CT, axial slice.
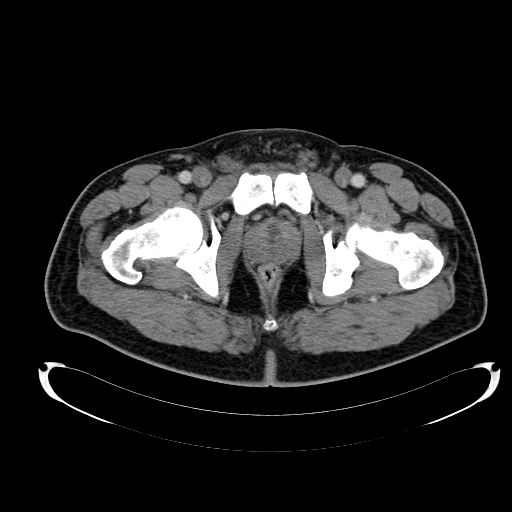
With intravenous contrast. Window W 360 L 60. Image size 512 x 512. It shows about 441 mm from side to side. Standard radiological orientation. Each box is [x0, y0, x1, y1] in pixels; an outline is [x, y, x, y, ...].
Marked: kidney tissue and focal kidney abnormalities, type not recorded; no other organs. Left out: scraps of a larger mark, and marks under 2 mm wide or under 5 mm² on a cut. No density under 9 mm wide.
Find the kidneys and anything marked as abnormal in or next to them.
This slice is roughly 18 cm below the level of the kidneys and shows no kidney.